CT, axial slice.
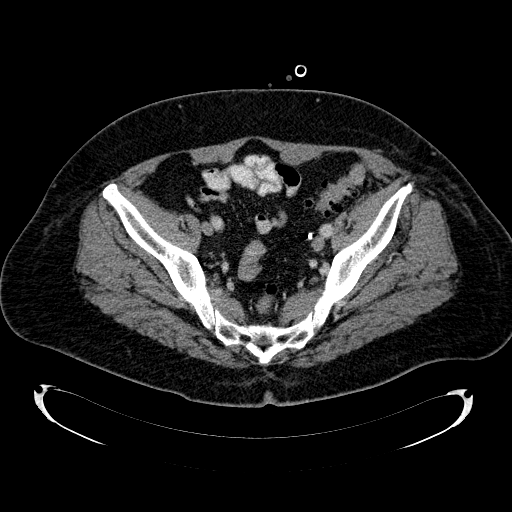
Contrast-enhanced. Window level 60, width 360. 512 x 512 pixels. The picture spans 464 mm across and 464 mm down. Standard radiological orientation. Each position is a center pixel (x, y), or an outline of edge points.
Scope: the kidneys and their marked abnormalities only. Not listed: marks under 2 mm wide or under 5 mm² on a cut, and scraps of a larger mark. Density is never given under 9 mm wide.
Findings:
This slice is roughly 13 cm below the level of the kidneys and shows no kidney.